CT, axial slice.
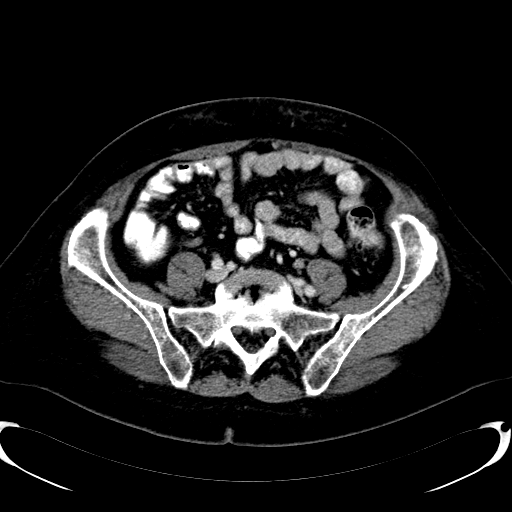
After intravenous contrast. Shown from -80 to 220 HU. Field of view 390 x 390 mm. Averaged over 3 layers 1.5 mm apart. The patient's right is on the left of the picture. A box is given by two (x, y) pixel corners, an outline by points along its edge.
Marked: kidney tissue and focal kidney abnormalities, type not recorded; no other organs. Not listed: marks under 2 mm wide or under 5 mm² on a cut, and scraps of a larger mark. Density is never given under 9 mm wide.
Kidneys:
This slice is roughly 6 cm below the level of the kidney and shows no kidney.